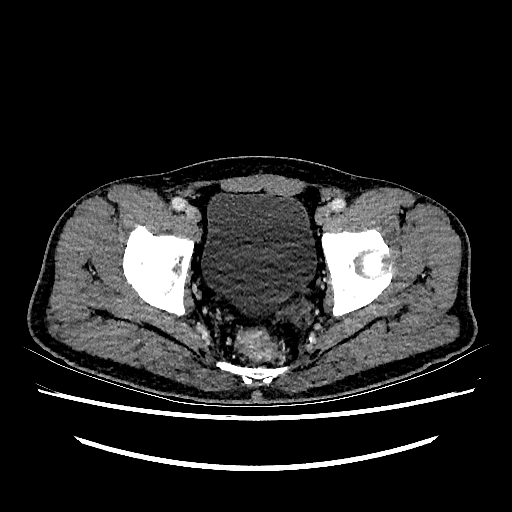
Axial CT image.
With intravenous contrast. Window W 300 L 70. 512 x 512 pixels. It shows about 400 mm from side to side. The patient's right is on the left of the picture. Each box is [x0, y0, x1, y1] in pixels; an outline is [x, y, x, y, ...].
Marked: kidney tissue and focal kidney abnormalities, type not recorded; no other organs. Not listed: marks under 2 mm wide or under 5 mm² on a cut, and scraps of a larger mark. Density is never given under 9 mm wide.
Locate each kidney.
No kidney is on this slice, which lies about 15 cm below the level of the kidneys.
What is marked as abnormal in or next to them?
None.